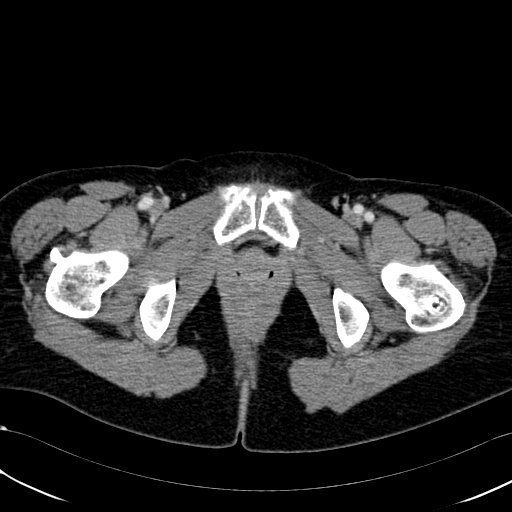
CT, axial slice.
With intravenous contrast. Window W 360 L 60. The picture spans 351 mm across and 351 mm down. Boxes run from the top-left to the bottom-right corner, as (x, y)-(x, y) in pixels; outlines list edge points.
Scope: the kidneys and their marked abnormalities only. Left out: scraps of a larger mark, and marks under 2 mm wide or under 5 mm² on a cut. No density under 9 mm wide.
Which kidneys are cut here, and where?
This slice is about 20 cm below the level of the kidneys and shows no kidney.
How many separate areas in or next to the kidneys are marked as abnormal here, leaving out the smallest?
None.